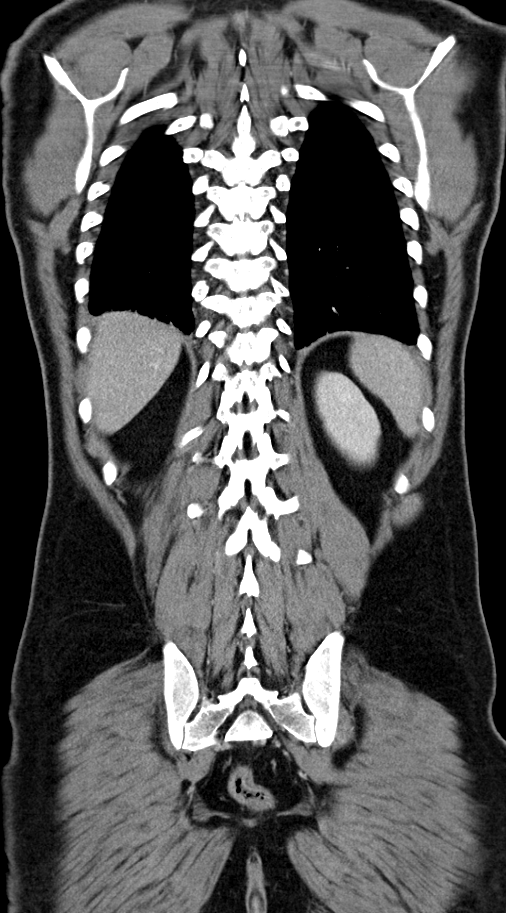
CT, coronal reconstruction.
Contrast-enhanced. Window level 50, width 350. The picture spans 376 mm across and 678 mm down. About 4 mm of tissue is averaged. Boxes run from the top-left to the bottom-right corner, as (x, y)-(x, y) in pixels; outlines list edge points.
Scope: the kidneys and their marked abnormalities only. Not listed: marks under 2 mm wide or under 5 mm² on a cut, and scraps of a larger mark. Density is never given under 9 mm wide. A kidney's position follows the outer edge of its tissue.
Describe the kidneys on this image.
The right kidney is not seen on this cut. Left kidney tissue: outline (333, 372) (343, 375) (353, 383) (369, 404) (377, 418) (378, 427) (380, 431) (380, 439) (377, 445) (377, 453) (374, 457) (374, 461) (371, 462) (369, 460) (367, 463) (357, 463) (355, 460) (349, 458) (337, 447) (327, 433) (317, 406) (317, 386) (318, 379) (323, 373).
No focal lesion is recorded in the left kidney on this cut.